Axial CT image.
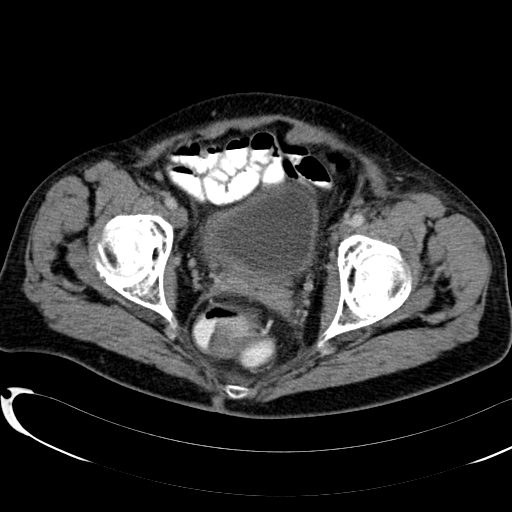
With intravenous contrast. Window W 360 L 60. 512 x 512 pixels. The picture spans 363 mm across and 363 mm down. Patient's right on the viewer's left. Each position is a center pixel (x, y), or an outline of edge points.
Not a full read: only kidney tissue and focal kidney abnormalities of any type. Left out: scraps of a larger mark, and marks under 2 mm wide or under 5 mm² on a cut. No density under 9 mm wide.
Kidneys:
This slice is roughly 11 cm below the level of the kidneys and shows no kidney.